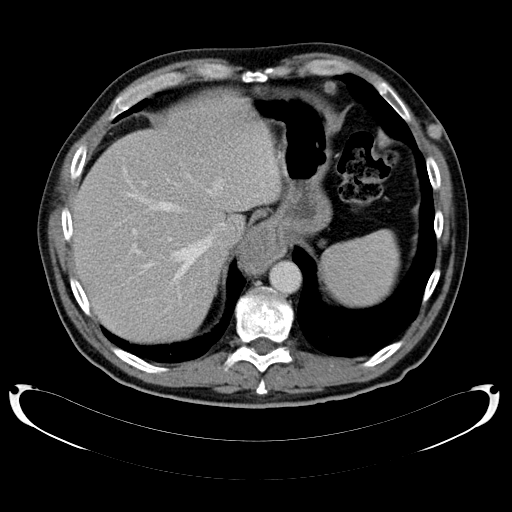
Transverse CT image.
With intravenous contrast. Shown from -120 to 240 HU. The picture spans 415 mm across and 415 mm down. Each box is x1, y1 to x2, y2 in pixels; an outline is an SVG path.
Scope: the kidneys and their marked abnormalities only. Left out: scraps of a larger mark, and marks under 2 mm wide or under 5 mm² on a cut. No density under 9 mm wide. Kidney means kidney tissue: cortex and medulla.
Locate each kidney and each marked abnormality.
No kidney is on this slice, which lies about 5 cm above the level of the kidneys.